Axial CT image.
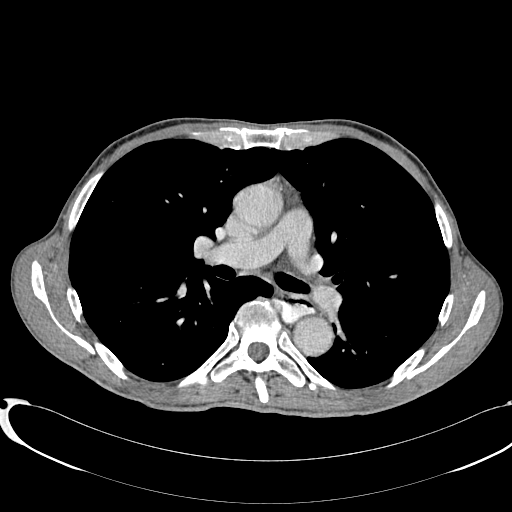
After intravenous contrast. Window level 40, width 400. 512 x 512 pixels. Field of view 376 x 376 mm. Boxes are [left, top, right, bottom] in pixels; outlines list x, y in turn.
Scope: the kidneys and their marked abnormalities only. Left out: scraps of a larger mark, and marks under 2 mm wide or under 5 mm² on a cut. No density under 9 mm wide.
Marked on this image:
This slice is roughly 14 cm above the level of the kidneys and shows no kidney.